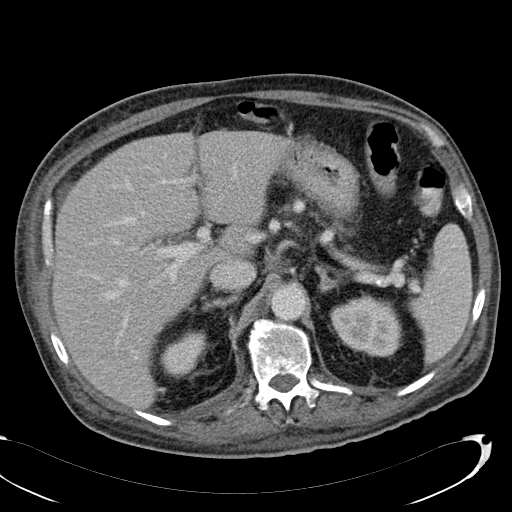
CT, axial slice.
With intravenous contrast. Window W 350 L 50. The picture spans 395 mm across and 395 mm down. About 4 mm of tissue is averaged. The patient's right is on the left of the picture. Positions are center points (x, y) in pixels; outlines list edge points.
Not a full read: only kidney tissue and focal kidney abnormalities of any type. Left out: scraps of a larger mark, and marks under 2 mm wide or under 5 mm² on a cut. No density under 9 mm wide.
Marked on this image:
Right kidney tissue: outline (191, 333) (204, 334) (207, 343) (205, 350) (198, 357) (196, 367) (191, 372) (185, 373) (184, 375) (170, 375) (169, 373) (165, 372) (165, 369) (162, 366) (163, 353) (165, 352) (167, 346) (171, 343) (177, 342) (181, 338). Left kidney tissue: outline (363, 297) (372, 298) (376, 301) (386, 303) (391, 307) (395, 315) (397, 316) (399, 324) (401, 325) (401, 338) (399, 339) (398, 350) (393, 355) (372, 356) (364, 353) (363, 351) (356, 351) (351, 349) (341, 340) (336, 330) (334, 329) (331, 319) (331, 312) (333, 308) (345, 305) (347, 302) (352, 301) (353, 299); the slice crosses its upper pole.
No focal abnormality is recorded in either kidney on this cut.